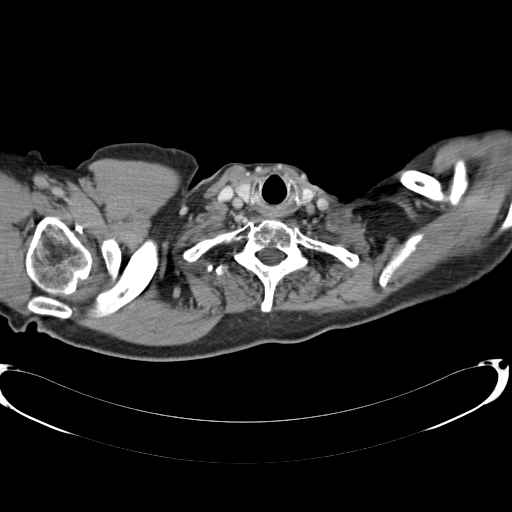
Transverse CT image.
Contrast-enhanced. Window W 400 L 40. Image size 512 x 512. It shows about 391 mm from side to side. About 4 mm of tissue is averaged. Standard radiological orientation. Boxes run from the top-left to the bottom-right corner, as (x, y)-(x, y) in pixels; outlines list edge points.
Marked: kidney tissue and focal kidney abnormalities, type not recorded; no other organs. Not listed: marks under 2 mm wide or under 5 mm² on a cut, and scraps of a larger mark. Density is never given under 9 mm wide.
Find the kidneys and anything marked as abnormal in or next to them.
No kidney is on this slice, which lies roughly 30 cm above the level of the kidneys.